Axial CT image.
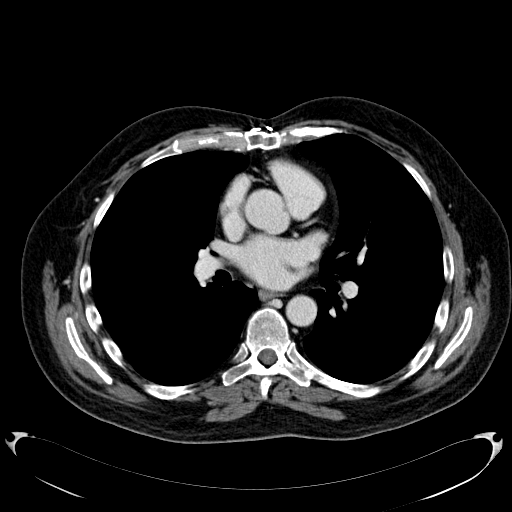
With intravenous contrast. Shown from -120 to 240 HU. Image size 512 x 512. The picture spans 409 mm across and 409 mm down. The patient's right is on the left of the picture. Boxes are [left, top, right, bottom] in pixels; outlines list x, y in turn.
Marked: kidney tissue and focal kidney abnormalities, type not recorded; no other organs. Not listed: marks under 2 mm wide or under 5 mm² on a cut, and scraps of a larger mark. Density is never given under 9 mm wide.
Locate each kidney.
The slice lies above the level of the kidneys, by roughly 11 cm; no kidney tissue is cut.
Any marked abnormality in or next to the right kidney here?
No.
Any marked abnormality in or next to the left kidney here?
No.